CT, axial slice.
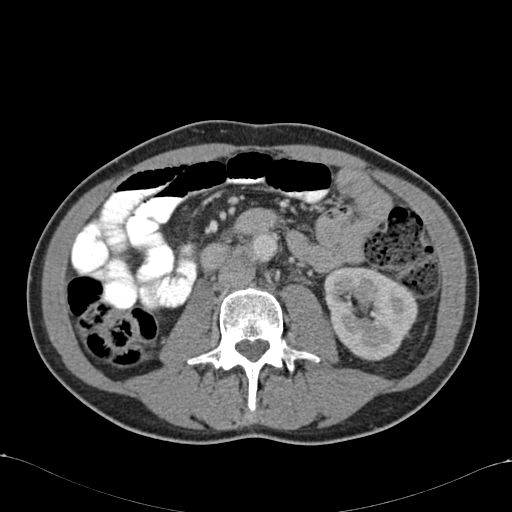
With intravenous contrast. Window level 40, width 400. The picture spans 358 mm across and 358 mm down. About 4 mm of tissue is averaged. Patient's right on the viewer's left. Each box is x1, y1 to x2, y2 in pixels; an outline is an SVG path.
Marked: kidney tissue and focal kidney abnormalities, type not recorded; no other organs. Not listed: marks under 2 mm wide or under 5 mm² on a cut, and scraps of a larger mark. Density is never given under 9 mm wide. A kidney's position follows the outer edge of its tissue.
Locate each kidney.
The right renal fossa holds no kidney. Left kidney tissue: outline M346 268H363L376 270L381 275L389 277L394 282L406 287L415 297L416 304L418 305V315L416 316L415 322L413 323L408 335L403 339L402 343L400 344L399 349L389 358L380 360L360 358L359 356L355 355L336 335L335 329L333 328L332 320L330 319V310L328 304L326 303L325 282L326 277L331 275L333 272H335L336 270Z.
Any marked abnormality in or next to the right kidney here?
No.
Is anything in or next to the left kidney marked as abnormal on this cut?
No. The left kidney shows no marked abnormality here.